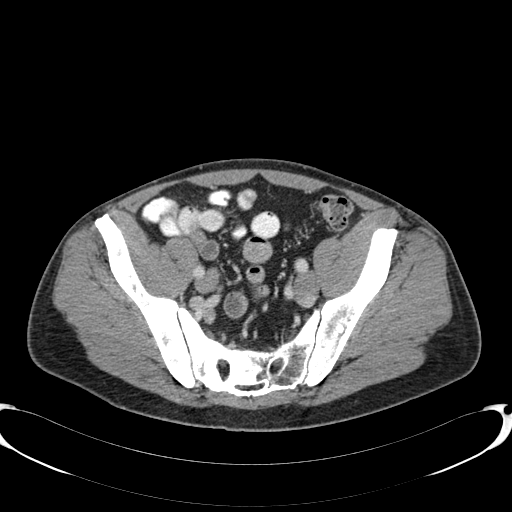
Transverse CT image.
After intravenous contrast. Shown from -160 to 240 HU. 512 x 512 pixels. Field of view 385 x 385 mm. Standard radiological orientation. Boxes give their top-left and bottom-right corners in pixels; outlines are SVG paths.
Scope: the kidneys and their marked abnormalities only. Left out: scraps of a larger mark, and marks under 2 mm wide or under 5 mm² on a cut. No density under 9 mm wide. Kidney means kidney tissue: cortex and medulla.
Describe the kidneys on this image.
The slice lies below the level of the kidneys, by about 9 cm; no kidney tissue is cut.